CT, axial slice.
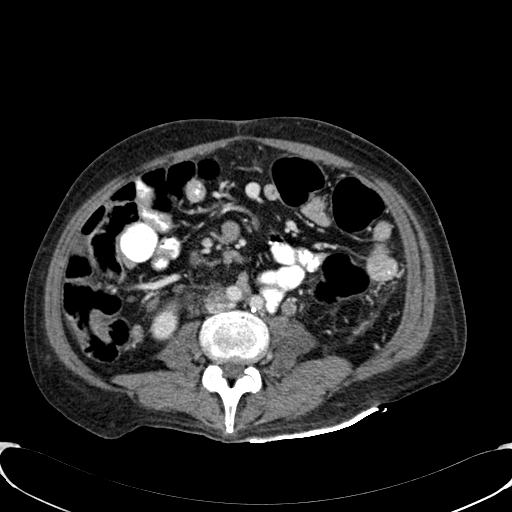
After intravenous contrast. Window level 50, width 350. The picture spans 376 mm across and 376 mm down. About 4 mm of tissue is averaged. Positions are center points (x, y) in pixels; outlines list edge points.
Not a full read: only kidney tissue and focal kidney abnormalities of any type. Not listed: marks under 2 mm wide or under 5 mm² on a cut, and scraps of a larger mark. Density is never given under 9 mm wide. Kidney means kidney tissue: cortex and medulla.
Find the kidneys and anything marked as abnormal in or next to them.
Right kidney tissue: outline (165, 311) (171, 311) (175, 316) (176, 318) (176, 328) (168, 336) (164, 338) (157, 338) (152, 332) (152, 326) (155, 322) (156, 317), cut through its lower third. The left kidney is not seen on this cut.
No focal lesion is recorded in the right kidney on this cut.